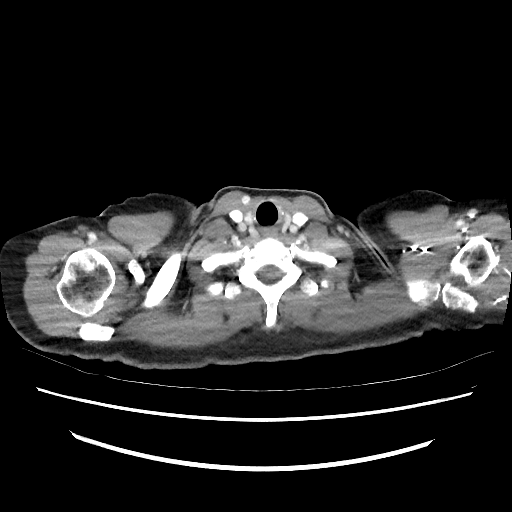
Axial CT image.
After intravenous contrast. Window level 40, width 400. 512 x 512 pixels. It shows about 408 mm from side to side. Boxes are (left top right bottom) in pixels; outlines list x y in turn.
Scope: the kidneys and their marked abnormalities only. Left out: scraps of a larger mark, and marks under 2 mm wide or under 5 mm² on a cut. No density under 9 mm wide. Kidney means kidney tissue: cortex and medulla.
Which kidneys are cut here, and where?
The slice lies above the level of the kidneys, by about 27 cm; no kidney tissue is cut.
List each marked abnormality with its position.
None.